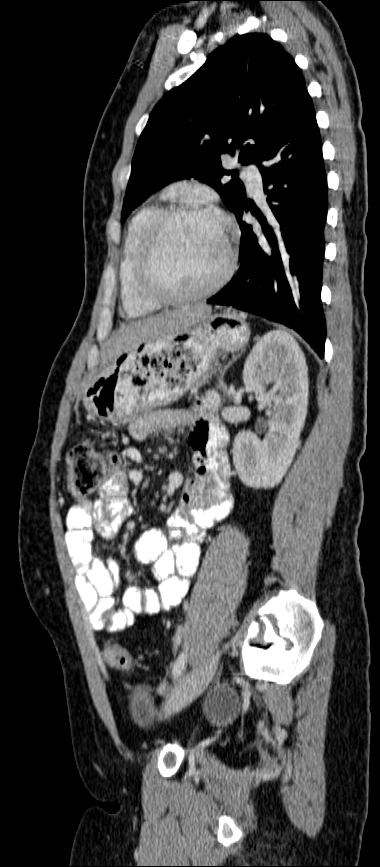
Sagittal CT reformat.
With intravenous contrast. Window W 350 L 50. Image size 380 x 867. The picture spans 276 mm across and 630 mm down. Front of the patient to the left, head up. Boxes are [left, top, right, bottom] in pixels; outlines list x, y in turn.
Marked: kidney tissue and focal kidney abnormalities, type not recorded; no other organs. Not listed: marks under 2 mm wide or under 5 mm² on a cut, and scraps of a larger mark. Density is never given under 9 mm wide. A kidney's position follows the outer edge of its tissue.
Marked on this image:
Left kidney tissue: outline [277, 328, 285, 328, 295, 337, 298, 346, 304, 354, 305, 369, 308, 381, 307, 393, 309, 396, 309, 407, 298, 439, 296, 456, 293, 458, 294, 460, 283, 481, 273, 487, 246, 487, 239, 477, 235, 462, 233, 460, 233, 448, 236, 434, 243, 429, 249, 429, 253, 431, 258, 438, 262, 440, 265, 437, 266, 432, 268, 430, 269, 416, 268, 409, 266, 408, 264, 402, 263, 401, 262, 404, 259, 404, 258, 400, 254, 396, 255, 394, 246, 388, 244, 384, 243, 370, 246, 364, 247, 357, 257, 341, 267, 332, 275, 330].
No focal abnormality is recorded in the left kidney on this cut.